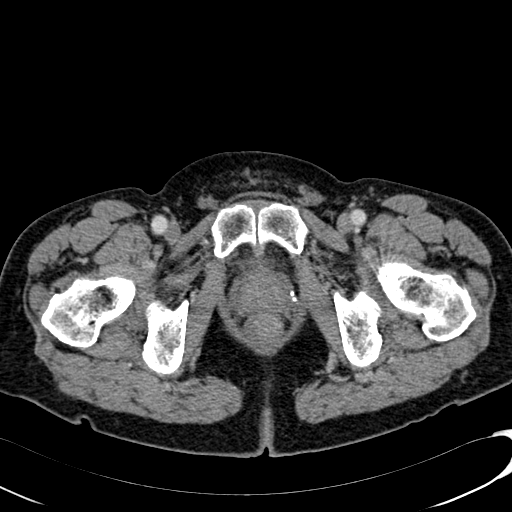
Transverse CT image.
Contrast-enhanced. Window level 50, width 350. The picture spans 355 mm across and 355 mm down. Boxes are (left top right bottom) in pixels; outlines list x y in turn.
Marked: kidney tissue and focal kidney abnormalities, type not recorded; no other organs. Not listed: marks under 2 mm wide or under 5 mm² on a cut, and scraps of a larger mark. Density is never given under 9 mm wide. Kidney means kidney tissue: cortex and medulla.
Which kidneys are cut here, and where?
The slice lies below the level of the kidneys, by about 18 cm; no kidney tissue is cut.
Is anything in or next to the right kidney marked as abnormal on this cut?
No.
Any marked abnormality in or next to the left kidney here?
No.